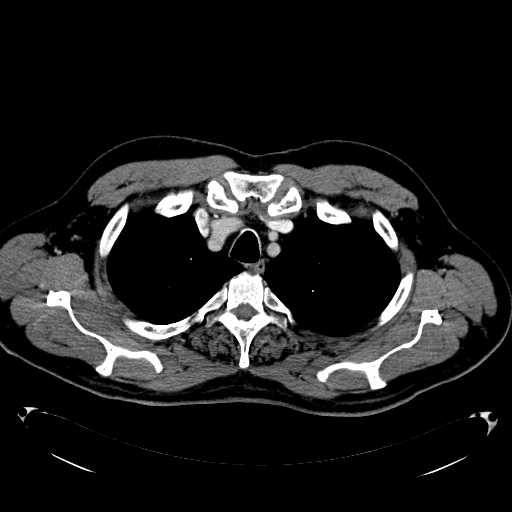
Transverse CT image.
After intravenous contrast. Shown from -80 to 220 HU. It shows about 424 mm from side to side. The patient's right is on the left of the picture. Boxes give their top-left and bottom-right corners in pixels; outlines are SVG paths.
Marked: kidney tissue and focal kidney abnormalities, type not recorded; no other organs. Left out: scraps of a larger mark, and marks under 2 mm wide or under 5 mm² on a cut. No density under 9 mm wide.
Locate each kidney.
No kidney is on this slice, which lies about 24 cm above the level of the kidney.
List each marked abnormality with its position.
None.